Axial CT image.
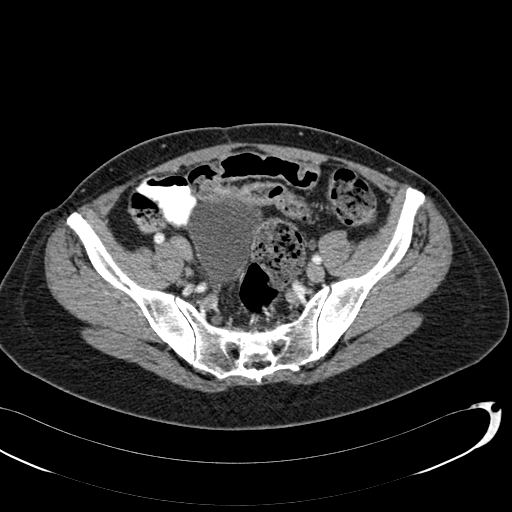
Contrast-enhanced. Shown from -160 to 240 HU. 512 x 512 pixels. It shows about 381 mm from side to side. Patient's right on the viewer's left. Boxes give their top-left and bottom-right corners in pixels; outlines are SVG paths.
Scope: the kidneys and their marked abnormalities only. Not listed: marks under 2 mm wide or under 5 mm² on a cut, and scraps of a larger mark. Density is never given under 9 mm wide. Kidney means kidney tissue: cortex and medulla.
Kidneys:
This slice is about 8 cm below the level of the kidneys and shows no kidney.